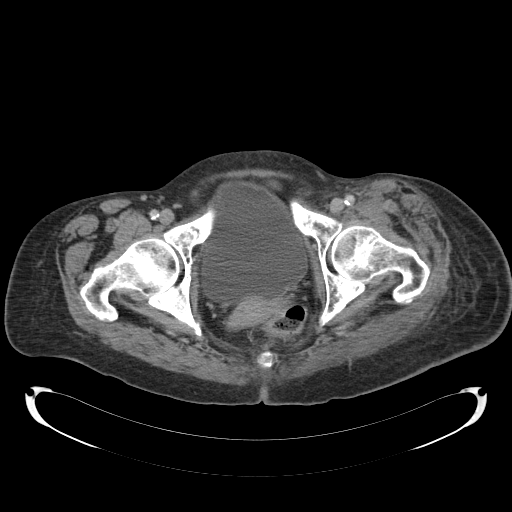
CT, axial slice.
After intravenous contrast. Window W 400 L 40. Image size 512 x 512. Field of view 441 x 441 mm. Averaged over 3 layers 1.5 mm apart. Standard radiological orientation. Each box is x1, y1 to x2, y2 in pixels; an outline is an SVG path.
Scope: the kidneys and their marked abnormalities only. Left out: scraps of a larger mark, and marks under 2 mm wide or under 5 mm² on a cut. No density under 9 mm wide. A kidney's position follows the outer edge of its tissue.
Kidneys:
No kidney is on this slice, which lies roughly 12 cm below the level of the kidneys.